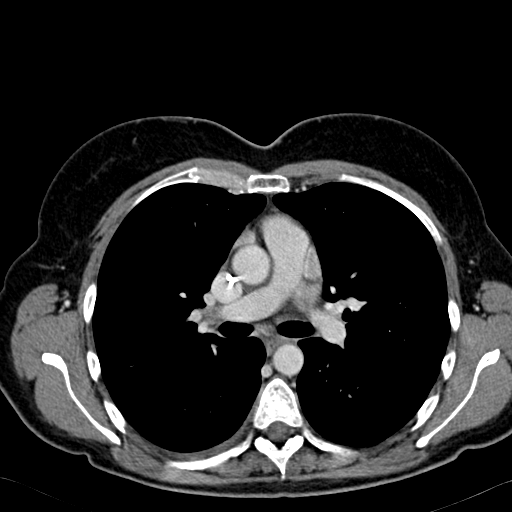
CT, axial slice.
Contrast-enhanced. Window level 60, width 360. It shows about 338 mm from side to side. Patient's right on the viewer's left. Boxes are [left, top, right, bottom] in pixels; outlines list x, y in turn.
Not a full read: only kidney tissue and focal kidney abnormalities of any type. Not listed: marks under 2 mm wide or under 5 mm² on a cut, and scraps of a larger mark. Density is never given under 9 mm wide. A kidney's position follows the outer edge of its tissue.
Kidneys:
The slice lies above the level of the kidneys, by roughly 13 cm; no kidney tissue is cut.